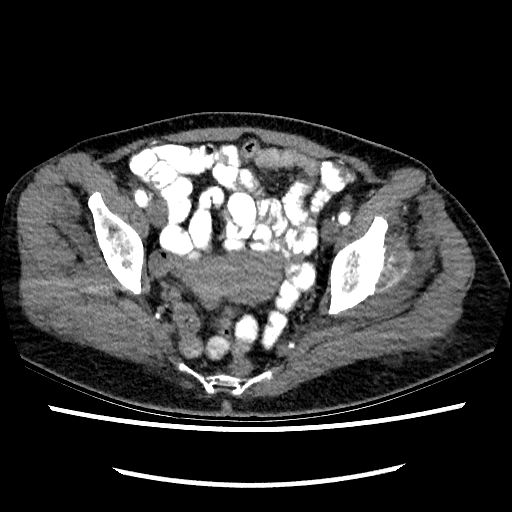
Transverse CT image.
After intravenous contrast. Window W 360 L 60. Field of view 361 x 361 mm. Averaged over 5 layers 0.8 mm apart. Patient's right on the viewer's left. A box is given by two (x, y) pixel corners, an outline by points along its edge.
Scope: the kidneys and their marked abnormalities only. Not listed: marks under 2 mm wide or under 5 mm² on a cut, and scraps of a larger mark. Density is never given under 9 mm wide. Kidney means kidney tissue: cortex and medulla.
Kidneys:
The slice lies below the level of the kidneys, by roughly 10 cm; no kidney tissue is cut.